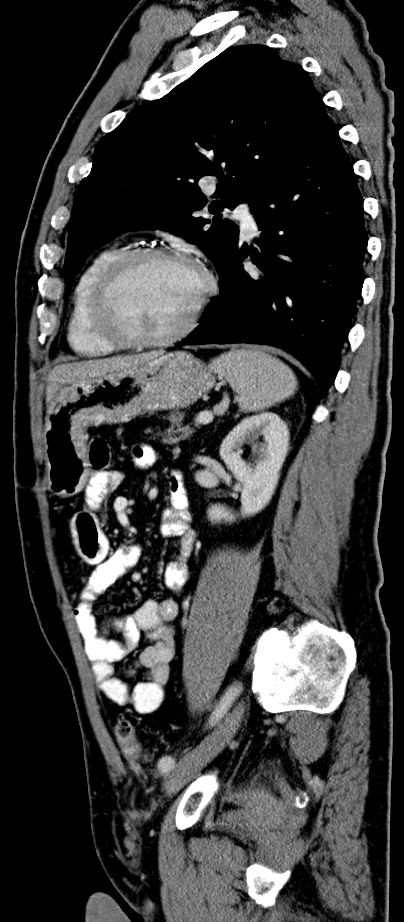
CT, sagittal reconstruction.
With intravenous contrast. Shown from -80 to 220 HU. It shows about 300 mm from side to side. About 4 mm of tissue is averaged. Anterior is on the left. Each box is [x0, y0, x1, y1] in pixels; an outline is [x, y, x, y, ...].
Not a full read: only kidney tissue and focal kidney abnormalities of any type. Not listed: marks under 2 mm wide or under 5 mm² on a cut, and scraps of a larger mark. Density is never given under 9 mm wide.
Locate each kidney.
Left kidney tissue: in two parts, outline [213, 505, 223, 505, 231, 515, 238, 517, 229, 518, 226, 521, 210, 522, 208, 521, 208, 515, 209, 511] and outline [262, 413, 272, 413, 284, 422, 289, 433, 287, 452, 283, 468, 271, 500, 258, 512, 252, 515, 242, 515, 242, 488, 234, 474, 221, 459, 220, 449, 222, 441, 227, 438, 232, 430, 240, 422, 251, 416].
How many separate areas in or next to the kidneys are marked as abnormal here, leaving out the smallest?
None.
No focal abnormality is marked in the left kidney on this image.